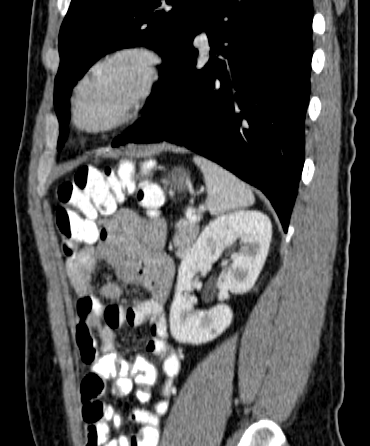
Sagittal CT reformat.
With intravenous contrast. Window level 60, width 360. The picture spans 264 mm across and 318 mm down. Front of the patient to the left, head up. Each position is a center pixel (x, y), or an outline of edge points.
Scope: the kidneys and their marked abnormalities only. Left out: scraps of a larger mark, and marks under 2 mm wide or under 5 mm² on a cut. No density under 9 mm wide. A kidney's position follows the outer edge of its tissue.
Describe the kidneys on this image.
Left kidney tissue: outline (237, 210) (258, 210) (263, 213) (266, 213) (271, 221) (270, 248) (268, 250) (266, 260) (261, 269) (259, 277) (254, 283) (253, 288) (249, 292) (246, 292) (241, 295) (233, 292) (229, 292) (227, 289) (227, 285) (224, 283) (224, 272) (225, 269) (231, 264) (233, 255) (238, 251) (240, 244) (238, 242) (235, 242) (233, 244) (226, 244) (222, 248) (221, 252) (218, 254) (217, 260) (210, 261) (209, 265) (202, 267) (201, 271) (197, 273) (193, 279) (193, 288) (190, 292) (186, 294) (186, 296) (191, 303) (191, 309) (193, 311) (207, 311) (217, 305) (227, 305) (232, 312) (231, 323) (220, 335) (206, 343) (178, 343) (173, 339) (172, 334) (170, 332) (169, 318) (170, 308) (176, 295) (177, 278) (179, 276) (181, 259) (186, 253) (186, 251) (198, 239) (203, 230) (212, 221) (227, 213) (232, 213).
No abnormality is recorded in the left kidney on this cut.